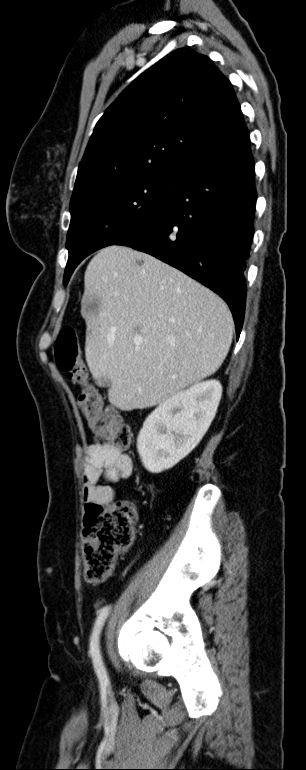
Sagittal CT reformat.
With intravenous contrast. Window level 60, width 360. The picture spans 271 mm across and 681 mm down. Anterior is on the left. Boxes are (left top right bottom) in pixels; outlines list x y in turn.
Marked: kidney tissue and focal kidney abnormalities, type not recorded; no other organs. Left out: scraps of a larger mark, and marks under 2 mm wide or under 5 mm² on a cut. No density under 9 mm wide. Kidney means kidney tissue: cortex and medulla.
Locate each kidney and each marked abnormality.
Right kidney tissue: outline (211 379 218 380 221 383 222 394 220 403 216 409 215 417 206 433 201 438 195 448 172 467 156 473 149 471 145 467 140 457 137 446 139 432 143 427 147 417 164 400 172 397 181 391 186 390 197 383).
No focal abnormality is marked in the right kidney on this image.